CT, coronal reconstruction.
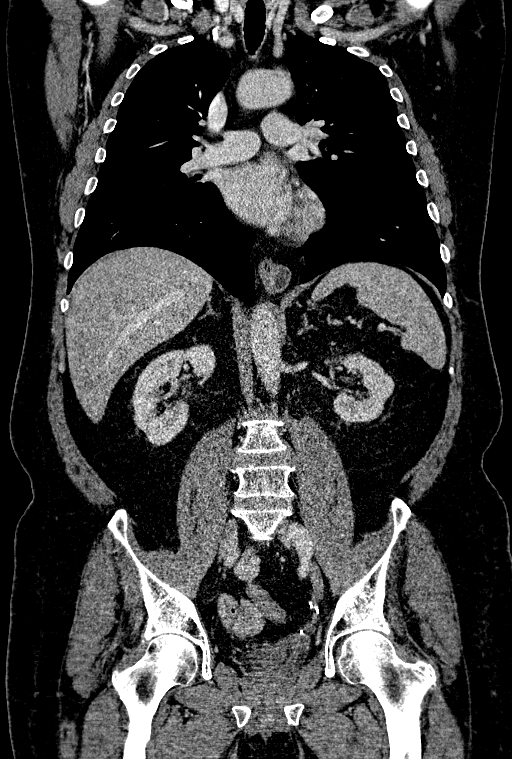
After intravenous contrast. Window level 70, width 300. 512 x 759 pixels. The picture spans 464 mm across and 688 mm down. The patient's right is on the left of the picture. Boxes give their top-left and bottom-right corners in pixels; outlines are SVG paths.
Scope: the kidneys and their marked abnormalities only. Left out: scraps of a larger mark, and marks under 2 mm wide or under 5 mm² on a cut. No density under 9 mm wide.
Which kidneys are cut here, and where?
Right kidney tissue: x1=130 y1=344 x2=217 y2=448. Left kidney x1=331 y1=351 x2=395 y2=425.
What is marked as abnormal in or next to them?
No focal abnormality is marked in either kidney on this image.